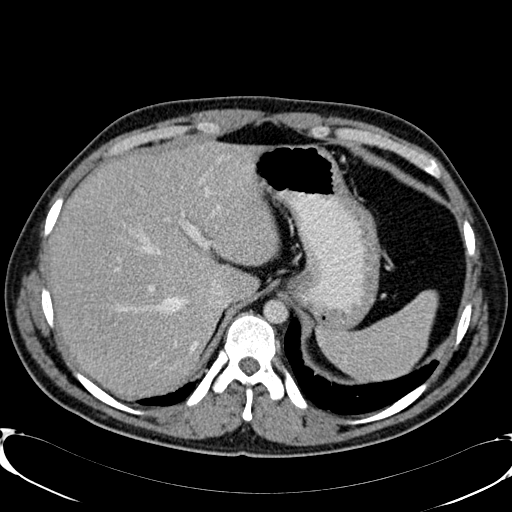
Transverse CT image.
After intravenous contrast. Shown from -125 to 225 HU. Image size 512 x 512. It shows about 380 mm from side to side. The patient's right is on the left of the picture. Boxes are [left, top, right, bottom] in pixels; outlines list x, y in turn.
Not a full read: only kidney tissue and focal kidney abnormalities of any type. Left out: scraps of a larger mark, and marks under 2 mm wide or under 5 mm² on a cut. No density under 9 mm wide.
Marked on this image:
No kidney is on this slice, which lies less than 3 cm above the level of the kidneys.